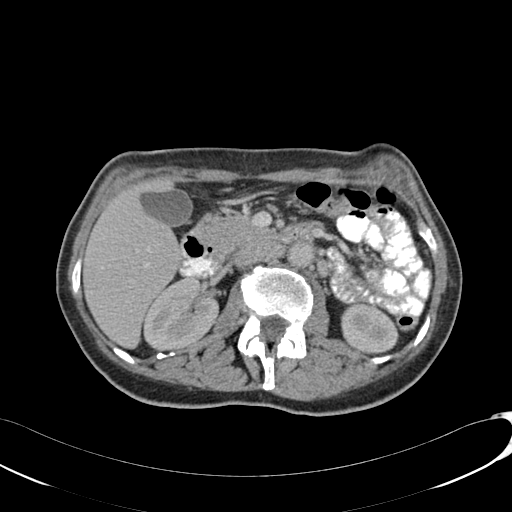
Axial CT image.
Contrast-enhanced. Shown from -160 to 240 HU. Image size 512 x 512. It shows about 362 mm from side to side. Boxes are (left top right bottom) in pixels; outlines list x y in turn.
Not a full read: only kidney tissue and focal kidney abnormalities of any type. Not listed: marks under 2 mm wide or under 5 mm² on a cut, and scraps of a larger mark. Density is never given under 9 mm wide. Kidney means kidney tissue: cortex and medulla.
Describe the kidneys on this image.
Right kidney tissue: outline (186 278 198 278 201 284 201 289 212 296 215 299 216 303 219 304 219 314 216 317 212 326 195 344 187 348 180 348 178 350 157 350 144 338 144 325 149 311 156 298 159 297 168 287). Left kidney tissue: outline (352 306 368 306 378 308 383 313 388 315 390 319 393 321 393 324 395 325 397 331 396 344 388 351 380 352 379 354 368 354 367 352 362 351 361 349 355 348 350 342 348 342 347 339 344 337 344 333 342 332 341 321 342 314 344 313 344 311 348 307); the slice crosses its lower pole.
No lesion is recorded in either kidney on this cut.